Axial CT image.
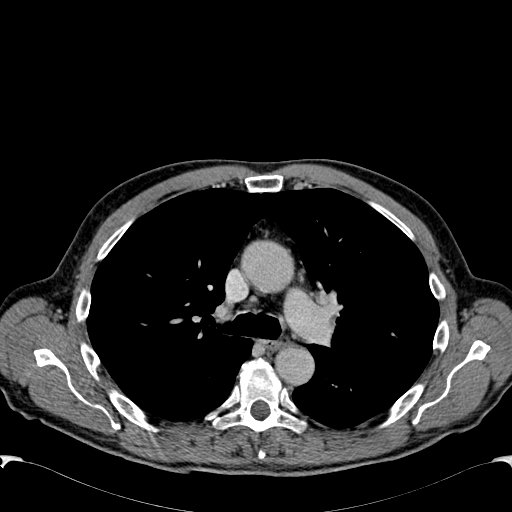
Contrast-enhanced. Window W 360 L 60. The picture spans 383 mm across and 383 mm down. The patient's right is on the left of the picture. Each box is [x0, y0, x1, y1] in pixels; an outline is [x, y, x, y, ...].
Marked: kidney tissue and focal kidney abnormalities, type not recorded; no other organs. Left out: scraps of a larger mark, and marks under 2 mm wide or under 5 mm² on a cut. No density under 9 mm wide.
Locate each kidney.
The slice lies above the level of the kidneys, by roughly 16 cm; no kidney tissue is cut.
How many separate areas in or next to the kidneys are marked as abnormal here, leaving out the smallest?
None.